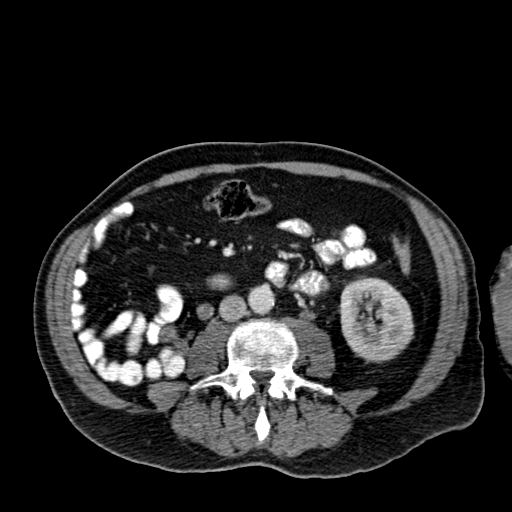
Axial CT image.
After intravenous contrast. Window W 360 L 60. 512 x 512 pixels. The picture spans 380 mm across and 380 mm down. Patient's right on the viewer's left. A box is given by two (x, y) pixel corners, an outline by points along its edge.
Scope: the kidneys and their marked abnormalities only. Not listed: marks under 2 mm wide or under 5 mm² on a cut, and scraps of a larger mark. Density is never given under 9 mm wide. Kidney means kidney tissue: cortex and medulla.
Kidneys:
No right kidney on this image. Left kidney tissue: (339, 276)-(416, 364), cut through its lower pole.
No abnormality is recorded in the left kidney on this cut.